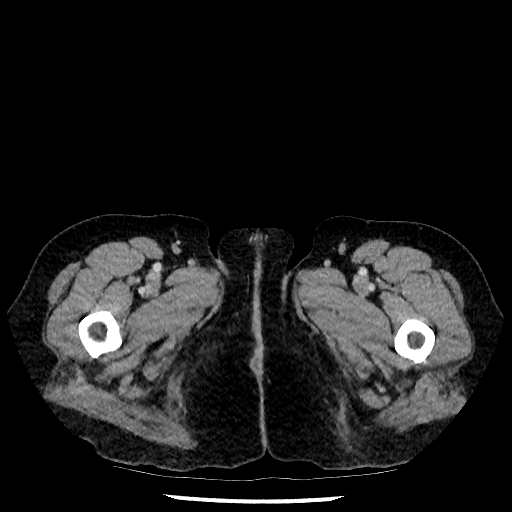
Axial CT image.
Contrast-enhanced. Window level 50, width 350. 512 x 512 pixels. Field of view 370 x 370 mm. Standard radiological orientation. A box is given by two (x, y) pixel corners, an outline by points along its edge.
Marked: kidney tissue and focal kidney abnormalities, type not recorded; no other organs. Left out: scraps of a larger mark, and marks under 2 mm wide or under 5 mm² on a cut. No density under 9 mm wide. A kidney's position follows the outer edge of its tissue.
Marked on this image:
This slice is roughly 22 cm below the level of the kidneys and shows no kidney.